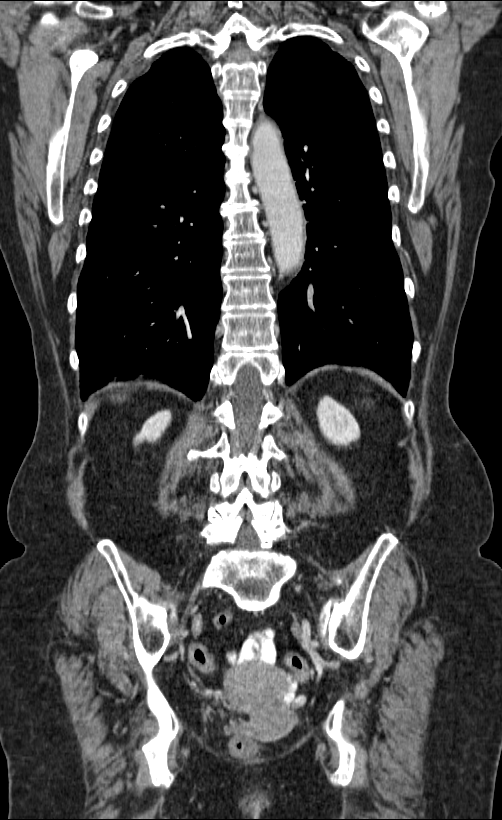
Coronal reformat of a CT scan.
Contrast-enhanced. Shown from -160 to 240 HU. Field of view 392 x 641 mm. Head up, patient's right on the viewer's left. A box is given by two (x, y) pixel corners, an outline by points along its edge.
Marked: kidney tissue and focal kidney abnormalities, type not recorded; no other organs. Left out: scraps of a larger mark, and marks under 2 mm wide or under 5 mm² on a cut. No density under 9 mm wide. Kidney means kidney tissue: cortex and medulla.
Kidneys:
Right kidney tissue: (132, 409)-(173, 446). Left kidney tissue: (315, 395)-(361, 447).
No abnormality is recorded in either kidney on this cut.